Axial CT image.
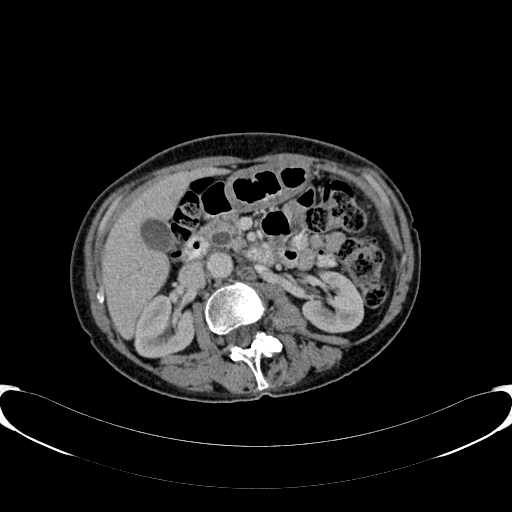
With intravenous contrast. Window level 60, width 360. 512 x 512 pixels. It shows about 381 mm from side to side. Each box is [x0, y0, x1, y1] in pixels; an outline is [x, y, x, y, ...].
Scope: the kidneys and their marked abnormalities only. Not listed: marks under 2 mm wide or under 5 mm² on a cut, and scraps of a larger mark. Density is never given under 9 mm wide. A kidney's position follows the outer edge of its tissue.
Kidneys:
Right kidney tissue: [132, 293, 196, 360], cut through its mid portion. The left renal parenchyma is at [300, 268, 366, 335], at the level of its mid portion.
No focal abnormality is marked in either kidney on this image.